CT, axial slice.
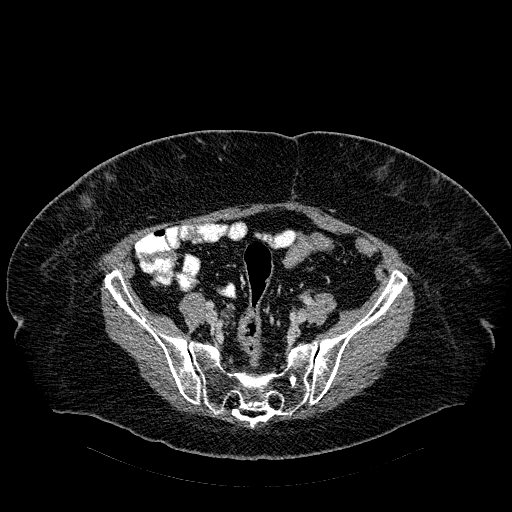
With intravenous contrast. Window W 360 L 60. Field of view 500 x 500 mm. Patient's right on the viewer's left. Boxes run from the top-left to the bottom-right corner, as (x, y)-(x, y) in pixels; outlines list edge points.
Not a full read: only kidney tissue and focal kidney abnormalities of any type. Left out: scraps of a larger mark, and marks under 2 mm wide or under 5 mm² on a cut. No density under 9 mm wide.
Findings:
No kidney is on this slice, which lies about 11 cm below the level of the kidneys.